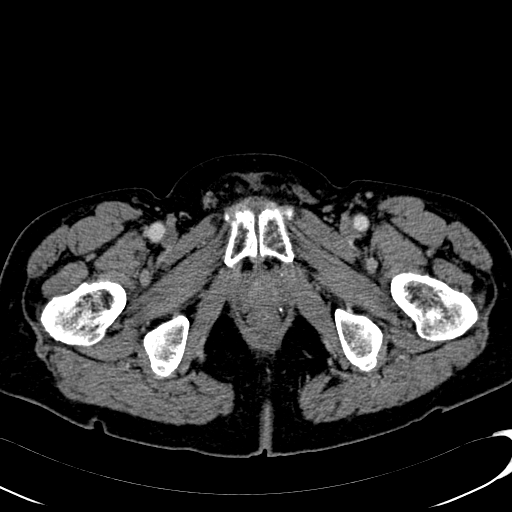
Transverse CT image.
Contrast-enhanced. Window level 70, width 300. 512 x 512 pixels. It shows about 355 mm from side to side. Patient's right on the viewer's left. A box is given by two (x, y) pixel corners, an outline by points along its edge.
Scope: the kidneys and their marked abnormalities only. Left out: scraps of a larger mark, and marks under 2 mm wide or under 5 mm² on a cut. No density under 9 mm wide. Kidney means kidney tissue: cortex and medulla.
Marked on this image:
This slice is roughly 19 cm below the level of the kidneys and shows no kidney.